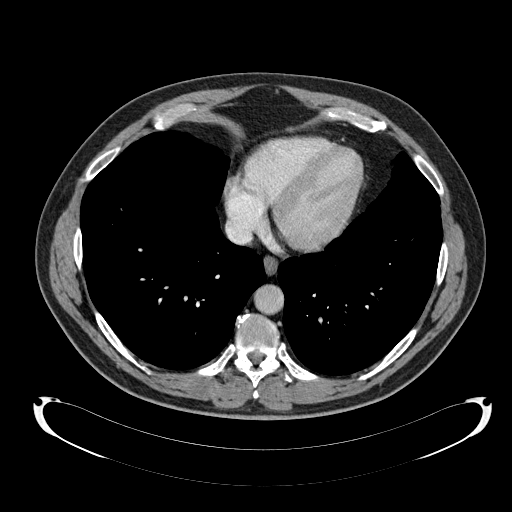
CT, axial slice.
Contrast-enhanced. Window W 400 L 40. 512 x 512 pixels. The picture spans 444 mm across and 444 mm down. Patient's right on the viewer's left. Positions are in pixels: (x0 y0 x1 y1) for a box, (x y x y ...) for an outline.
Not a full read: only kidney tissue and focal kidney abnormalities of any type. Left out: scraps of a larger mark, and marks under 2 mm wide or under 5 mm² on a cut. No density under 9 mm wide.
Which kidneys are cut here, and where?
No kidney is on this slice, which lies roughly 9 cm above the level of the kidneys.
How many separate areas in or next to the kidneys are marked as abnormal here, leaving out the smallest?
None.